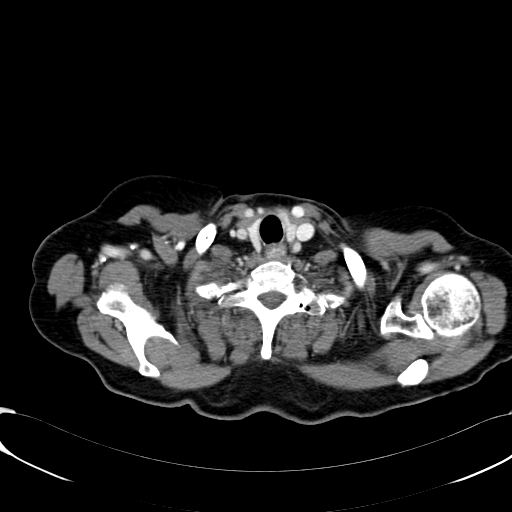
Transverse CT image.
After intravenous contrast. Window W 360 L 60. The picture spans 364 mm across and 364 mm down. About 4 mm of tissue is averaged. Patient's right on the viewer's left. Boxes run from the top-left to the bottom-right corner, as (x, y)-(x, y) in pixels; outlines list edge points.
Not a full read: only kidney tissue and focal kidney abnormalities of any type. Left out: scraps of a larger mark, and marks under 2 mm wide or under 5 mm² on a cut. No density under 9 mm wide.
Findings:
No kidney is on this slice, which lies about 29 cm above the level of the kidneys.